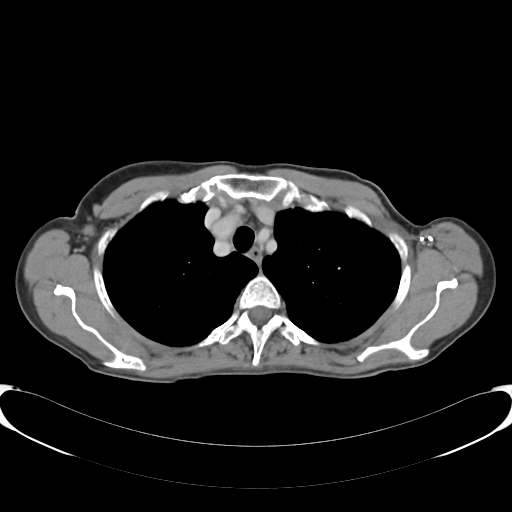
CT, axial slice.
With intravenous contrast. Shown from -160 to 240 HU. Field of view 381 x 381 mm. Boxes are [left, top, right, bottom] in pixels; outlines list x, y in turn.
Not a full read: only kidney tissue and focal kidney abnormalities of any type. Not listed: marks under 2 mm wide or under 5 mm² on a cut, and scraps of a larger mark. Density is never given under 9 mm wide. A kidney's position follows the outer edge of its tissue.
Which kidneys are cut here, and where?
The slice lies above the level of the kidneys, by roughly 20 cm; no kidney tissue is cut.
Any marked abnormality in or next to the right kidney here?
No.
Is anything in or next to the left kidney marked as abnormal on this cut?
No.